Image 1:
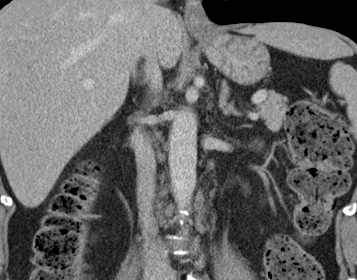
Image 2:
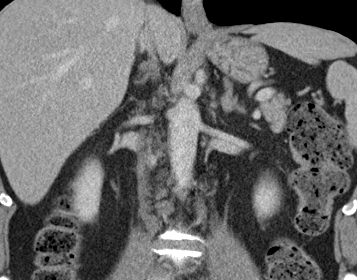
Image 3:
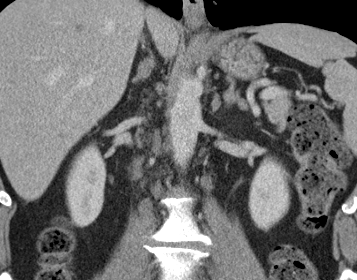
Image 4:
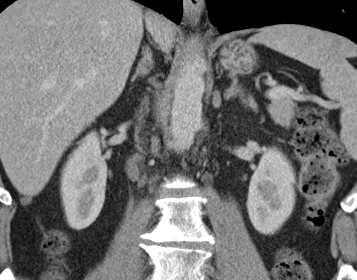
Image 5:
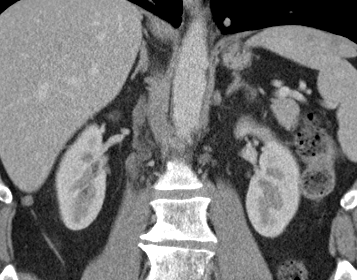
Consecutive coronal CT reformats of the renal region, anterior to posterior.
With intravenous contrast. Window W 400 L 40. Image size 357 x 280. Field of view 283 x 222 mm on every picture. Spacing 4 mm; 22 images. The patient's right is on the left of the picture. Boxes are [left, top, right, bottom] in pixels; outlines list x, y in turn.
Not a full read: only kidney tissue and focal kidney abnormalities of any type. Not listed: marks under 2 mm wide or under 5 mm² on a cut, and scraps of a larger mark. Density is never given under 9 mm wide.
The left kidney comes into view on image 2. The right kidney comes into view on image 2. On image 3, right kidney [63, 146, 108, 229] and left kidney [247, 154, 293, 231].
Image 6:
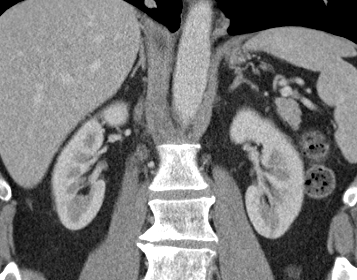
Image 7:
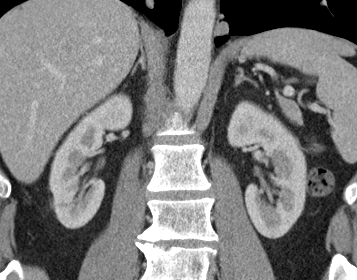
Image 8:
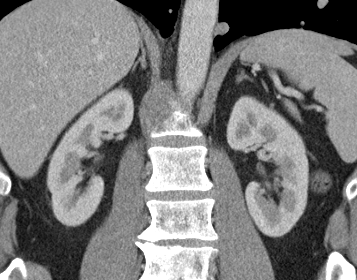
Image 8: right kidney [44, 87, 136, 229] and left kidney [225, 94, 311, 239]. Right renal focal lesion, lateral lower pole, on image 7 at [58, 203, 65, 207].
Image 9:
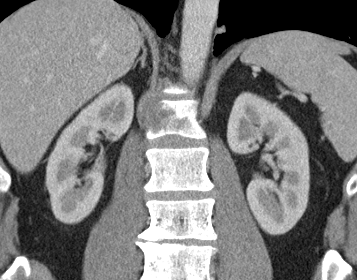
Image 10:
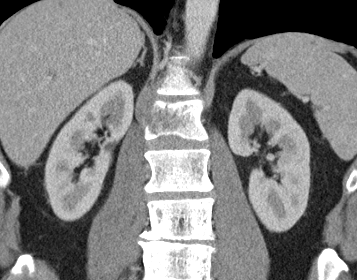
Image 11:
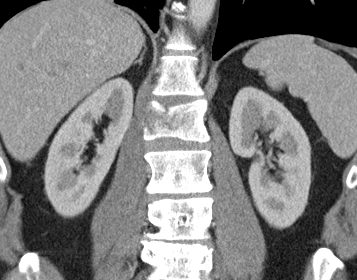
On image 10, right kidney [43, 78, 136, 223] and left kidney [226, 87, 313, 234]. A focal lesion on the left continues beyond image 11.
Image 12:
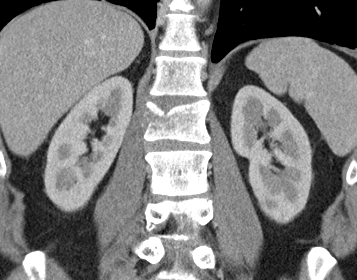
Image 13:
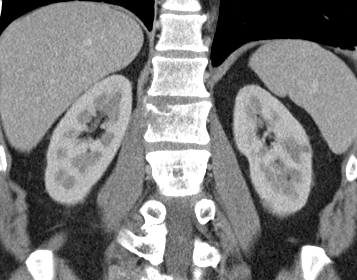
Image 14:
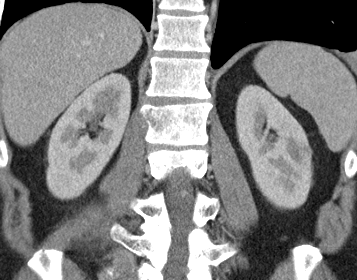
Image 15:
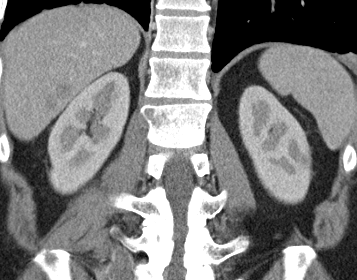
Image 14: right kidney [44, 71, 133, 201] and left kidney [234, 83, 314, 212]. Focal lesion of the left kidney, posteromedial lower pole, 10 by 6 mm, on images 11 to 13, widest on image 12 at [260, 198, 274, 209].
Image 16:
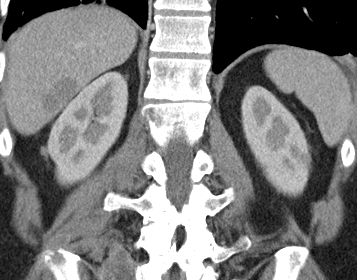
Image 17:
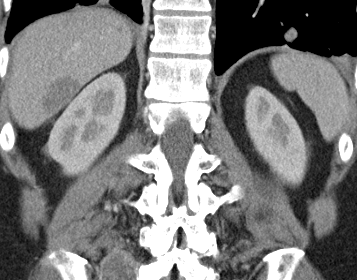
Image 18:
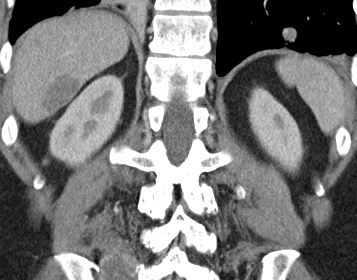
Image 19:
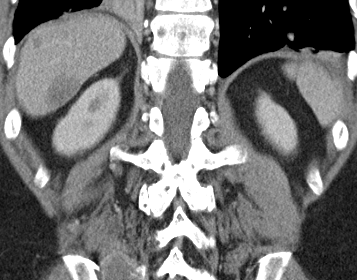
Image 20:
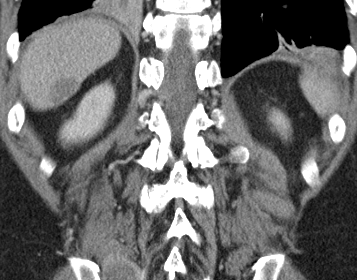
On image 18, right kidney [47, 73, 126, 170] and left kidney [249, 86, 306, 176]. Right renal focal lesion, posterolateral interpolar region, on image 16 at point (45, 155); marked on only a few slices. Focal lesion of the right kidney, posterolateral interpolar region, 8 by 7 mm, on images 16 to 17, widest on image 16 at [39, 144, 51, 155]. Left kidney: last seen on image 20.
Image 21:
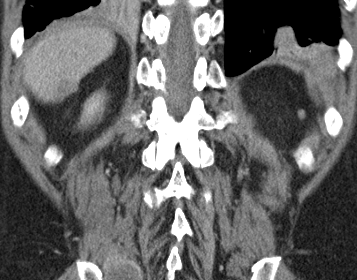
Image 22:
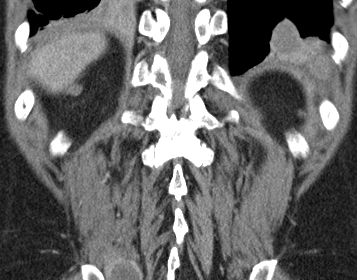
Image 21: right kidney [77, 91, 106, 130]. No focal lesion is marked on images 21 to 22. Right kidney: last seen on image 21.
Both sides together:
Right kidney: about 14 cm long, about 220 mL of kidney tissue, three marked focal lesions.
Left kidney: about 13 cm long, about 220 mL of kidney tissue, one marked focal lesion.